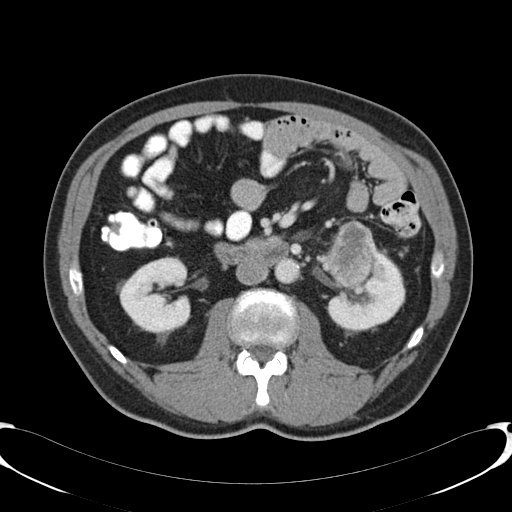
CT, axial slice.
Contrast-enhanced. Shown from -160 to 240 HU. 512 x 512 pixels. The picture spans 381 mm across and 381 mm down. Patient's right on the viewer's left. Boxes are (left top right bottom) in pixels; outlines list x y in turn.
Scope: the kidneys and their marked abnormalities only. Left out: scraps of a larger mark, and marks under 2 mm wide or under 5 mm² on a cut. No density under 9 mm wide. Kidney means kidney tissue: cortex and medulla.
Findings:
The right renal parenchyma is at (118 256 192 335). Left kidney tissue: outline (375 248 382 255 391 259 399 268 401 276 405 280 406 297 404 303 401 308 388 321 374 328 343 328 332 321 328 311 329 301 334 297 342 298 340 300 343 301 348 301 353 304 368 304 371 301 372 296 367 291 364 282 373 269); the slice crosses its mid portion.
The left kidney has a focal lesion of 50 x 35 mm, anterior part, outline (353 221 359 221 370 229 373 235 375 251 373 270 367 280 358 288 345 287 338 283 329 272 327 259 328 251 333 243 333 237 339 231 339 228 344 223); average density 75 HU, lower than the kidney tissue beside it (about 130 HU).
No focal lesion is recorded in the right kidney on this cut.